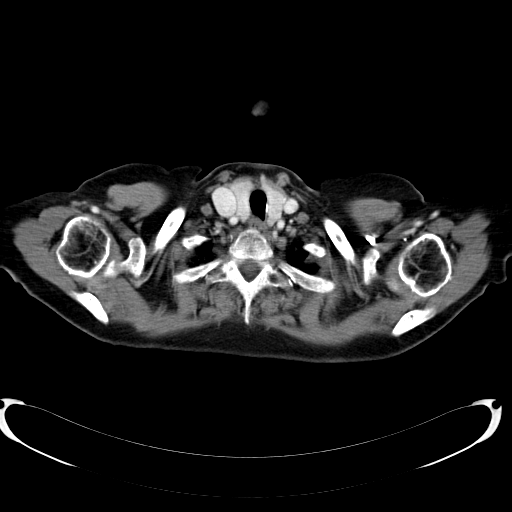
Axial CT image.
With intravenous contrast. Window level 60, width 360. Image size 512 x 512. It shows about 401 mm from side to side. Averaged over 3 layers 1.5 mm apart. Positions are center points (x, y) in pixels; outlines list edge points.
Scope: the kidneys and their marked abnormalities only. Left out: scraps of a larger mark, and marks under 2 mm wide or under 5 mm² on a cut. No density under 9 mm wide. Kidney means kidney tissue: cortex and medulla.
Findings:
The slice lies above the level of the kidneys, by roughly 23 cm; no kidney tissue is cut.